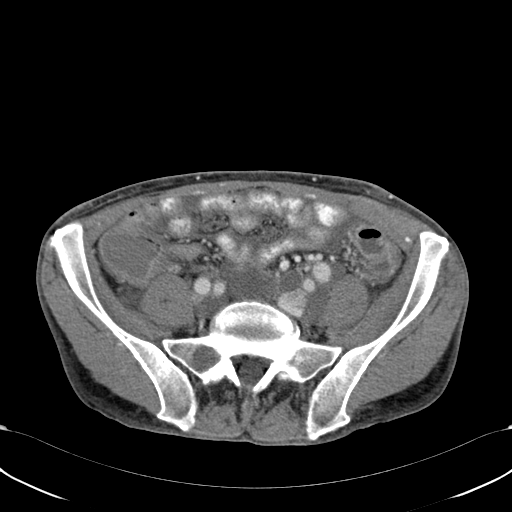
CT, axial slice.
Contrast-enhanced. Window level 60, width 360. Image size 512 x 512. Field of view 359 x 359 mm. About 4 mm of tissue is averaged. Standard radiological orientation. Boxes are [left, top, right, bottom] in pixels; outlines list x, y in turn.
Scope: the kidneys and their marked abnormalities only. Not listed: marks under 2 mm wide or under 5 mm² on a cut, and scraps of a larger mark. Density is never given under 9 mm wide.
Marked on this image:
This slice is roughly 5 cm below the level of the kidney and shows no kidney.